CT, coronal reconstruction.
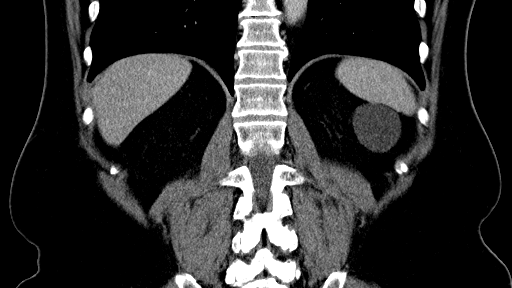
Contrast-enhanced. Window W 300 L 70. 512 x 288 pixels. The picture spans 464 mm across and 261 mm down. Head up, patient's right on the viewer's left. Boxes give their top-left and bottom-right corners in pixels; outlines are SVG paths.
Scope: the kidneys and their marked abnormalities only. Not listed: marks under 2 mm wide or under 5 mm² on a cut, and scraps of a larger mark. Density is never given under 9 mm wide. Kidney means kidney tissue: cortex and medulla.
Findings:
No right kidney on this image. On the left, this cut meets only the focal abnormality; it joins the kidney tissue on other slices.
[{"finding": "focal abnormality", "kidney": "left", "size": "4.8 x 4.3 cm", "density": "about 0 HU inside, close to water in density", "location": "outline M370 102L384 103L391 106L397 112L400 120V136L396 143L386 152L377 153L365 147L363 144L360 143L355 132L353 119L356 109L359 106Z"}]